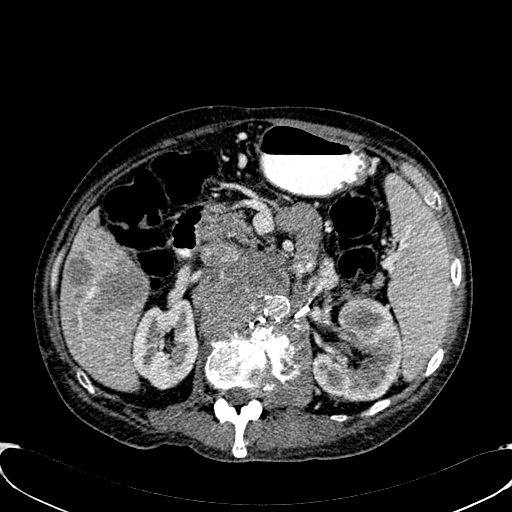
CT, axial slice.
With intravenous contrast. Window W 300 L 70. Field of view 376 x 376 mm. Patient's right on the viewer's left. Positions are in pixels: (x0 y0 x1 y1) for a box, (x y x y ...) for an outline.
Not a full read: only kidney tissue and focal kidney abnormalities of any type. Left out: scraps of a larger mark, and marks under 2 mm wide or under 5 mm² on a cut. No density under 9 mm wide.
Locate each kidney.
Right kidney tissue: outline (180 301 187 301 192 308 194 329 196 330 198 344 197 357 189 373 184 376 175 387 159 389 152 385 150 380 143 377 136 366 134 359 134 342 137 327 145 315 154 308 158 308 162 313 168 313 172 309 172 307 177 302). Left kidney tissue: outline (357 300 375 300 381 303 389 312 390 317 393 320 393 323 398 329 399 339 401 343 401 362 397 369 395 378 388 388 375 399 350 399 345 395 330 392 320 385 313 372 315 359 317 356 320 355 327 355 333 358 342 368 349 368 355 370 361 369 368 361 372 359 372 354 361 345 359 340 355 336 345 331 340 320 340 313 343 306), cut through its mid portion.
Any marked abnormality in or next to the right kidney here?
No. No focal abnormality is marked in the right kidney on this image.
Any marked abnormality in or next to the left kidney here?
No. No focal abnormality is marked in the left kidney on this image.